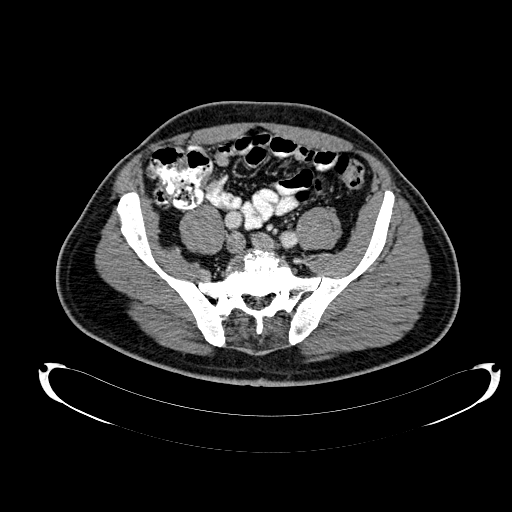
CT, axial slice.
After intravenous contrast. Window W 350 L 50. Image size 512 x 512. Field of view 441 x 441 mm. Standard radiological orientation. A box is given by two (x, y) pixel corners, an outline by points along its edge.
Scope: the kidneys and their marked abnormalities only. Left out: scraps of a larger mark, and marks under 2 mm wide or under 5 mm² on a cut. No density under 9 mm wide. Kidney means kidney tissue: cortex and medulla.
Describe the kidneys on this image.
The slice lies below the level of the kidneys, by roughly 8 cm; no kidney tissue is cut.